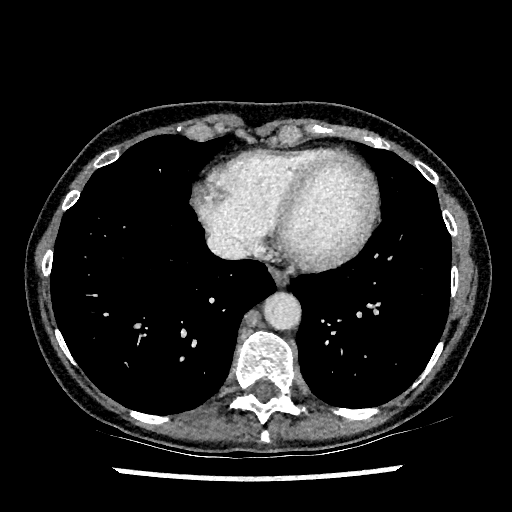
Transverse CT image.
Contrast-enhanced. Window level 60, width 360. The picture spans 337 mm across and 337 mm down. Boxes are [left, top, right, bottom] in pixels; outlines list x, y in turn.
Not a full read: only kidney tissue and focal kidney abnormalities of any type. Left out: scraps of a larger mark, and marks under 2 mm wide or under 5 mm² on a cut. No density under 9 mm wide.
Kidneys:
The slice lies above the level of the kidneys, by about 6 cm; no kidney tissue is cut.